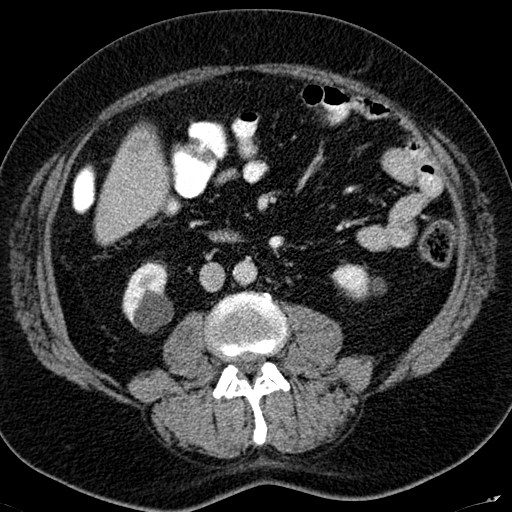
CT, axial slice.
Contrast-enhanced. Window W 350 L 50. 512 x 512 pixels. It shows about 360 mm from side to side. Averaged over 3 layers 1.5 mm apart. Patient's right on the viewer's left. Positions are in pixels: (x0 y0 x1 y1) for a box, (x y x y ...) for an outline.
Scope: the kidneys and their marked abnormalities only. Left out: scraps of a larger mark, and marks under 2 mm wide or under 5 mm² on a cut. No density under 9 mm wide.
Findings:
Right kidney tissue: outline (147 264 158 264 162 267 166 276 166 282 163 288 164 294 147 289 139 302 138 308 134 312 132 320 124 309 124 297 129 289 129 284 132 276 139 268), at the level of its lower third. The left renal parenchyma is at (332 263 372 299), at the level of its lower third.
The right kidney has a focal abnormality of 32 mm, posterior part, at (131 288 176 335); mean about 10 HU, close to water in density, lower than the kidney tissue beside it (about 155 HU). 12 mm focal abnormality of the left kidney, lateral part, at (370 277 387 296); mean about 10 HU, close to water in density.
Impression: two marked focal abnormalities on this image; the largest, on the right, measures 32 mm.